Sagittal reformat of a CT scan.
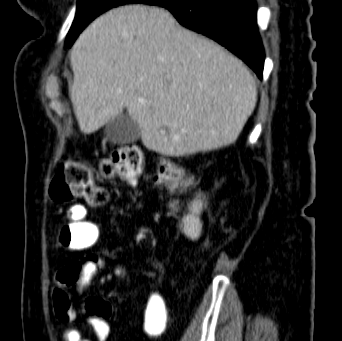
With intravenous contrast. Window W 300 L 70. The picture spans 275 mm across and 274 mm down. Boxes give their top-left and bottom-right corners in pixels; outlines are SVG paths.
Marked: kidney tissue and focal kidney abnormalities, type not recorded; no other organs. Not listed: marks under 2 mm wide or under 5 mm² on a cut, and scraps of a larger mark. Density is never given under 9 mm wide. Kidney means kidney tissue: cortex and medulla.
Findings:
Right kidney x1=180 y1=199 x2=205 y2=241.